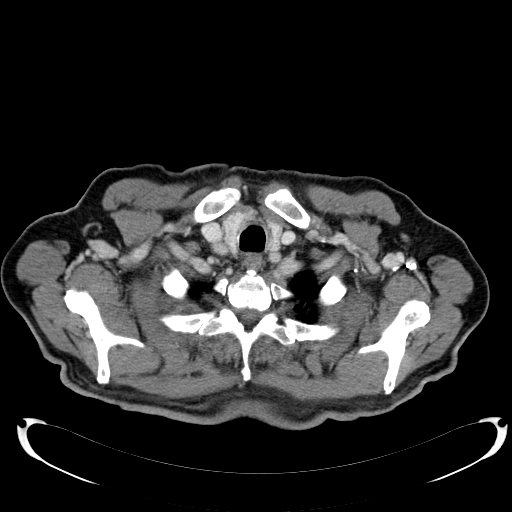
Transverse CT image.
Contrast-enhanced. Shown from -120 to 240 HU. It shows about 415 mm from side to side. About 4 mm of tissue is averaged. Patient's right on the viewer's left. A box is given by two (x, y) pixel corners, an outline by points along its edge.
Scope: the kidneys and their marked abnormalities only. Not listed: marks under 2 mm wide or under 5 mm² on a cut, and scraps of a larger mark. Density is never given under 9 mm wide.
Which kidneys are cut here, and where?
The slice lies above the level of the kidneys, by about 29 cm; no kidney tissue is cut.
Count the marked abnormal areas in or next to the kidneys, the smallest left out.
None.